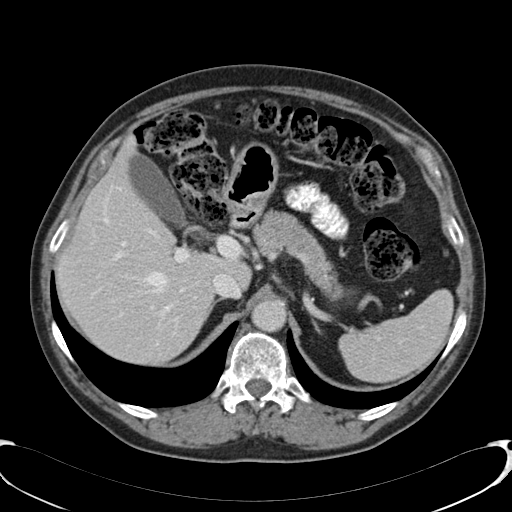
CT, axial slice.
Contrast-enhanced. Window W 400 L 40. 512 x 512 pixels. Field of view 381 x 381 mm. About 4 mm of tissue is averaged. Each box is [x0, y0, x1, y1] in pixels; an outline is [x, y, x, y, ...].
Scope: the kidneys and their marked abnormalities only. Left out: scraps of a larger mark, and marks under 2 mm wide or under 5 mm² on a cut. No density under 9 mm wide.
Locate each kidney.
The slice lies above the level of the kidneys, by less than 3 cm; no kidney tissue is cut.
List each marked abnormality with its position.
None.